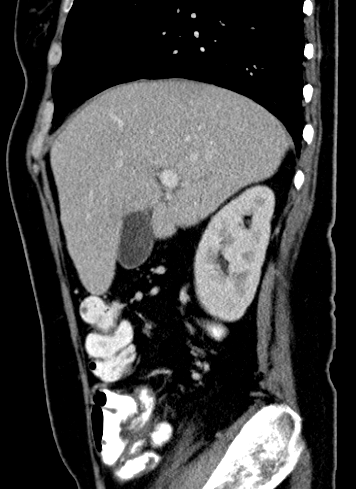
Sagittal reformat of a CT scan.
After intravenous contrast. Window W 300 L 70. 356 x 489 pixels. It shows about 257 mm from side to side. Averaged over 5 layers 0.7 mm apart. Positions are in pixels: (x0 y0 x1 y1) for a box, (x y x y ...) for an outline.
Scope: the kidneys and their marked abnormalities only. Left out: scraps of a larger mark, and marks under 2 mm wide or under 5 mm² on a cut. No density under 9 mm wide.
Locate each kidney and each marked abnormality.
Right kidney tissue: (192 184 278 323).